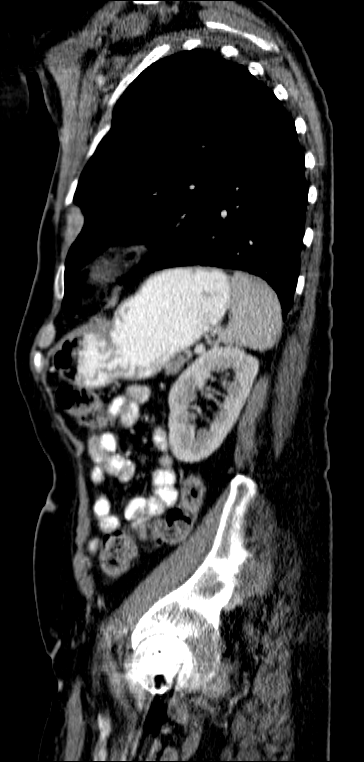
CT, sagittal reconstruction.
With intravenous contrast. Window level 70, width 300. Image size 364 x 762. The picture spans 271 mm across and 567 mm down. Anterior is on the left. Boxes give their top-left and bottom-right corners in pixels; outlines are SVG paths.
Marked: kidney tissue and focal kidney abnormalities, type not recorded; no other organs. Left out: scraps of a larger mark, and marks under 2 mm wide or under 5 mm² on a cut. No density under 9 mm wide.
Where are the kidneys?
Left kidney tissue: outline M212 347L238 348L252 355L259 361V372L255 378V381L247 400L236 422L231 431L226 436L223 443L215 452L203 460L189 464L177 460L172 451L169 439L168 422L170 415L169 393L171 387L186 368L194 363L202 353Z.
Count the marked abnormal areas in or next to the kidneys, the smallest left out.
None.
The left kidney shows no marked focal lesion here.